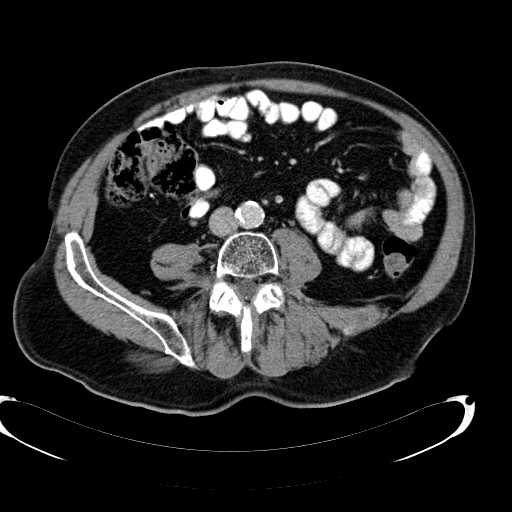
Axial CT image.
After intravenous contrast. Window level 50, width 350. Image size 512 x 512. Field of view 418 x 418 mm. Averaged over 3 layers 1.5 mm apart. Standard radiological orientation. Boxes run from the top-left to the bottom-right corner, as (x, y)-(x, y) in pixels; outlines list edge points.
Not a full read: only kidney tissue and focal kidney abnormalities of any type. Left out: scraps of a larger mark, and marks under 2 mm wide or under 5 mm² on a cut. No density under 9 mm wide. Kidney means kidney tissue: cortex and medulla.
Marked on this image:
This slice is less than 3 cm below the level of the kidneys and shows no kidney.